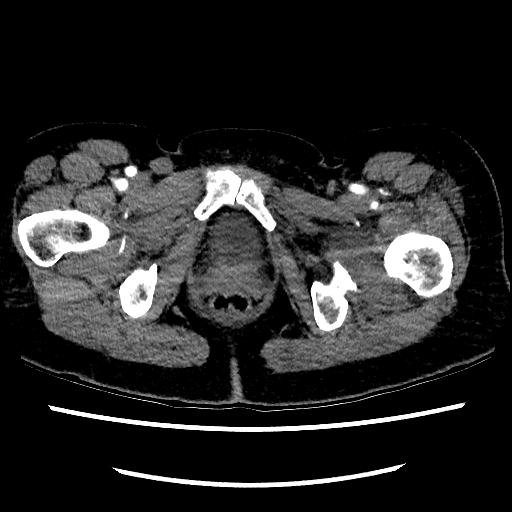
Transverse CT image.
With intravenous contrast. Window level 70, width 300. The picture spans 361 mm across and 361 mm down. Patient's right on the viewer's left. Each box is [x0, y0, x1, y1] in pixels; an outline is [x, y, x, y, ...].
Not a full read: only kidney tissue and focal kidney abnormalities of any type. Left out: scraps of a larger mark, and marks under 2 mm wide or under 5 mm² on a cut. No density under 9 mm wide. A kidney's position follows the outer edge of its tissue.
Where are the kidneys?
The slice lies below the level of the kidneys, by about 17 cm; no kidney tissue is cut.
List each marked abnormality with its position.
None.